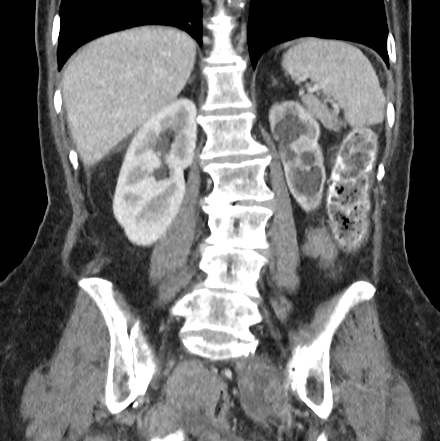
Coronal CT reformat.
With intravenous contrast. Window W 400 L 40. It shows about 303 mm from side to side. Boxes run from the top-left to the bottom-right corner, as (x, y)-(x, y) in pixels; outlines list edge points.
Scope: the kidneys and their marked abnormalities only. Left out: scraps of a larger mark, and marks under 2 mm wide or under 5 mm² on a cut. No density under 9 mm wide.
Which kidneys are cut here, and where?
Right kidney (111, 97)-(199, 247). Left kidney tissue: (267, 100)-(329, 212).
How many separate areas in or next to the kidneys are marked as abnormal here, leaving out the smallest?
None.
No abnormality is recorded in either kidney on this cut.